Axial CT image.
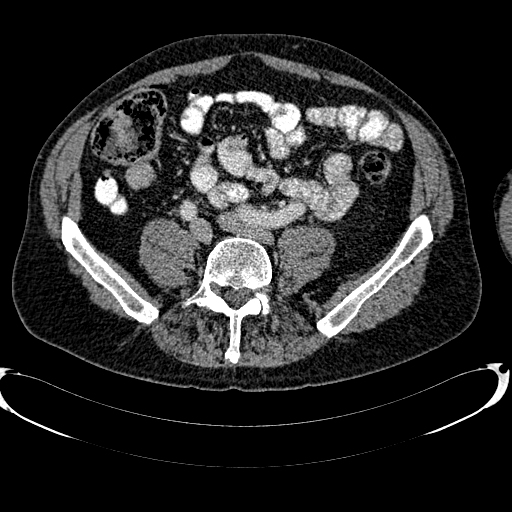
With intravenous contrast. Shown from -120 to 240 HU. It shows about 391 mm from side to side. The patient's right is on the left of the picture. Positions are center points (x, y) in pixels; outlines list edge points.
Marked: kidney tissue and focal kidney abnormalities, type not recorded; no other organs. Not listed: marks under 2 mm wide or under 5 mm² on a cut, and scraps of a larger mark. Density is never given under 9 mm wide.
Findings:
No kidney is on this slice, which lies about 3 cm below the level of the kidneys.